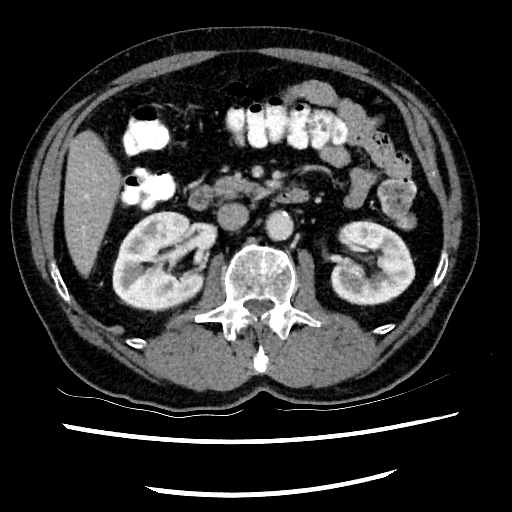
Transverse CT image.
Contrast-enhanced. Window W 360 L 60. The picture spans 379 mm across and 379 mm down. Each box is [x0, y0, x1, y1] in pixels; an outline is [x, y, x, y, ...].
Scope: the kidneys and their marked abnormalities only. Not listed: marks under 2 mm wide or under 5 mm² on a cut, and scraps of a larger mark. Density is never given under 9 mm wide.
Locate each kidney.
Right kidney tissue: outline [159, 212, 175, 212, 179, 215, 185, 216, 189, 221, 189, 229, 188, 232, 182, 238, 173, 240, 166, 245, 161, 246, 150, 261, 143, 262, 141, 264, 143, 271, 146, 272, 151, 270, 163, 270, 175, 276, 178, 280, 186, 275, 201, 274, 203, 276, 203, 285, 195, 297, 187, 300, 175, 308, 168, 308, 164, 310, 148, 310, 136, 308, 124, 301, 116, 293, 115, 289, 113, 288, 113, 270, 119, 255, 120, 247, 127, 235, 143, 219]. Left kidney tissue: outline [354, 222, 376, 223, 388, 228, 389, 230, 393, 231, 395, 234, 399, 235, 403, 239, 405, 245, 407, 246, 409, 254, 411, 255, 412, 262, 415, 267, 415, 277, 413, 278, 411, 284, 404, 292, 402, 292, 399, 296, 395, 297, 394, 299, 386, 301, 385, 303, 351, 303, 350, 301, 347, 301, 340, 297, 332, 288, 332, 270, 340, 262, 347, 262, 351, 265, 358, 265, 363, 270, 365, 276, 368, 278, 379, 277, 381, 275, 381, 268, 378, 266, 377, 263, 378, 257, 381, 254, 381, 252, 379, 250, 367, 249, 364, 246, 351, 244, 345, 240, 340, 240, 340, 230, 347, 224], at the level of its middle third.
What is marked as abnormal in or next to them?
No focal abnormality is marked in either kidney on this image.